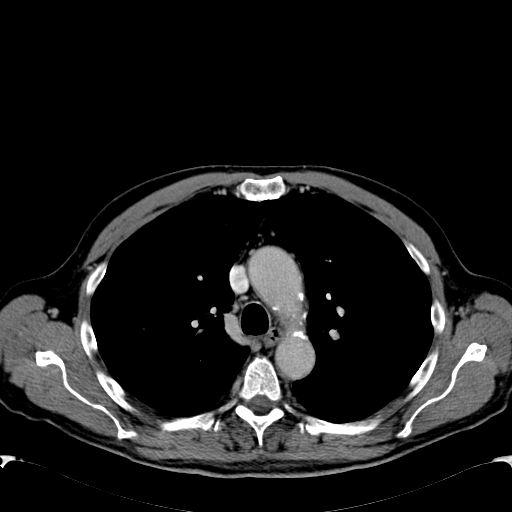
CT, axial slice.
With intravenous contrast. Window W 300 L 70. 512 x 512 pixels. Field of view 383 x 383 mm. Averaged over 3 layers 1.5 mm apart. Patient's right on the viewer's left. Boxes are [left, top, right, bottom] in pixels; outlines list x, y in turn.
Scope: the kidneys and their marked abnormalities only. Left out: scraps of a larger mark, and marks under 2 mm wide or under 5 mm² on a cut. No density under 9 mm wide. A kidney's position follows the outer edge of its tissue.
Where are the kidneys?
The slice lies above the level of the kidneys, by roughly 17 cm; no kidney tissue is cut.
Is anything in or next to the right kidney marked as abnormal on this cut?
No.
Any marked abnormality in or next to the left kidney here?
No.